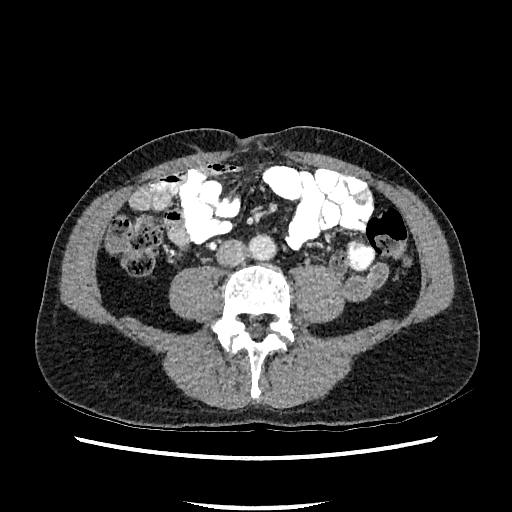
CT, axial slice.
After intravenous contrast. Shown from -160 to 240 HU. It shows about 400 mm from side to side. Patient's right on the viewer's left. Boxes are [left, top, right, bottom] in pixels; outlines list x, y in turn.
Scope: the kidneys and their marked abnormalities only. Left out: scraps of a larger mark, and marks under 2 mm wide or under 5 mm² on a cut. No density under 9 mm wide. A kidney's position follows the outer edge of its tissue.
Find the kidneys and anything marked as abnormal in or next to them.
The slice lies below the level of the kidneys, by roughly 4 cm; no kidney tissue is cut.